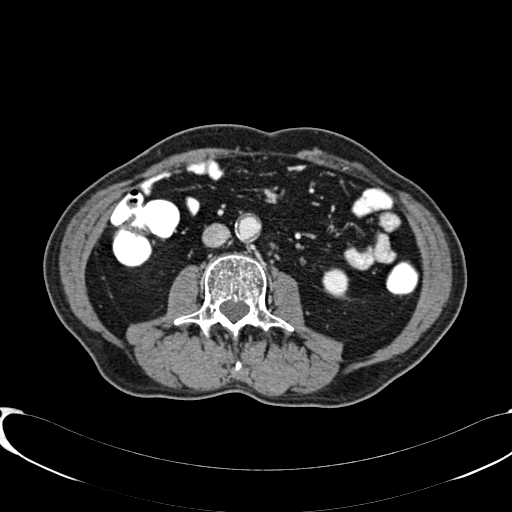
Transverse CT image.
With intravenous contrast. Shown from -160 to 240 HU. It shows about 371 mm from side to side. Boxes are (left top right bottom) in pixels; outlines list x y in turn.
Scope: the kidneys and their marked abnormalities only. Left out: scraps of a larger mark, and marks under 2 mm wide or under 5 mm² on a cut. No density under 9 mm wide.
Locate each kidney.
The right kidney ends at about this level. Left kidney (321 267 350 299), at the level of its lower pole.
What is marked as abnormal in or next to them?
No focal abnormality is marked in the left kidney on this image.